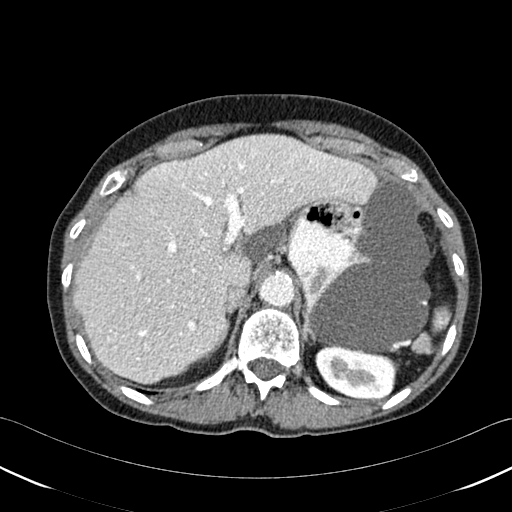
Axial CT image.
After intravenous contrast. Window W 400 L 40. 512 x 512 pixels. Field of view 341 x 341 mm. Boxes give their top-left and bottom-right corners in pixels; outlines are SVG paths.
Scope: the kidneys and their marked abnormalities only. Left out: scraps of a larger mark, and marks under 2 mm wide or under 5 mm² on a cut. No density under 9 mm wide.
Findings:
No right kidney on this image. Left kidney tissue: outline M326 348H345L346 350L363 351L364 353L386 357L388 360H390L393 367L395 368V381L393 382L392 390L384 398L381 399L351 398L348 395L339 392L327 383L326 379L323 377L317 366L318 353L320 351L325 350Z, cut through its upper third.
No lesion is recorded in the left kidney on this cut.